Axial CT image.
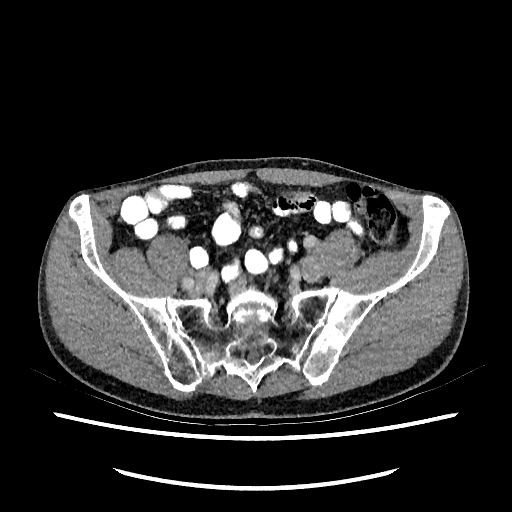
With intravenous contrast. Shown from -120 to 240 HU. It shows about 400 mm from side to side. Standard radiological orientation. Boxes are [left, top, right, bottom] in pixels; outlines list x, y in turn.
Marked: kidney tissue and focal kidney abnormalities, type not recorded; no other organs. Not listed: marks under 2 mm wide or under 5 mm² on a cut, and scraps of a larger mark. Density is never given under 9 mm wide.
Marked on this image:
This slice is roughly 10 cm below the level of the kidneys and shows no kidney.